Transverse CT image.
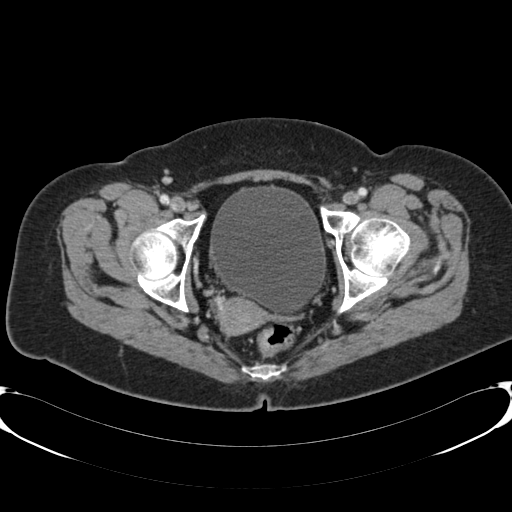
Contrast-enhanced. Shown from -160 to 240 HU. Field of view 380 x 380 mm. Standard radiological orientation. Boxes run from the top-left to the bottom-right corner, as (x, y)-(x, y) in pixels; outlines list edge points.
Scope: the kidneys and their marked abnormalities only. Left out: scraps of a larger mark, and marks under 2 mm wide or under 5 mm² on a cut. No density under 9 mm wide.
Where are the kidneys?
No kidney is on this slice, which lies about 15 cm below the level of the kidney.
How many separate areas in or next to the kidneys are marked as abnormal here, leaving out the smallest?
None.